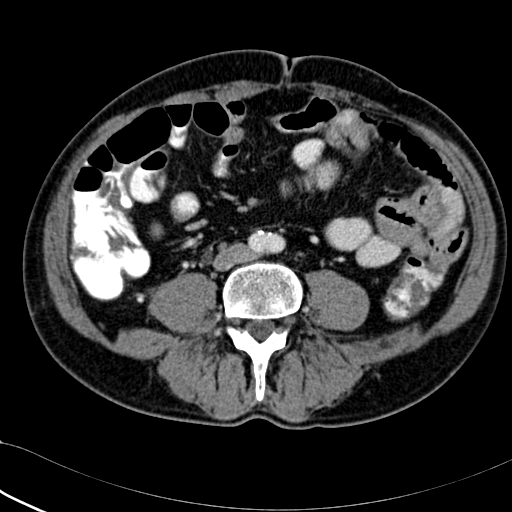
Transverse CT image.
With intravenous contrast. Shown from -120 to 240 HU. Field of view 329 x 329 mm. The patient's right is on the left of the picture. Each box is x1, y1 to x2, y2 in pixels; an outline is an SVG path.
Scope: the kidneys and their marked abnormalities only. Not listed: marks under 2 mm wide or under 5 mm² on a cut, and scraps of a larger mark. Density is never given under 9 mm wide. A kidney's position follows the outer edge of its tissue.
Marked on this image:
The slice lies below the level of the kidney, by less than 3 cm; no kidney tissue is cut.